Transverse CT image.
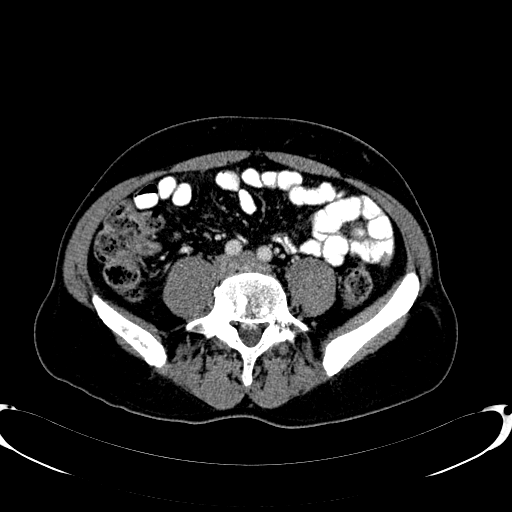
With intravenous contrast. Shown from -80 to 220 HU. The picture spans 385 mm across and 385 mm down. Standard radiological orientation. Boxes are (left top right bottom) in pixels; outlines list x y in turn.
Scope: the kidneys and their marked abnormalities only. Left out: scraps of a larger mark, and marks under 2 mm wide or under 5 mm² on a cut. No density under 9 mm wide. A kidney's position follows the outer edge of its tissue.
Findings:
This slice is roughly 3 cm below the level of the kidneys and shows no kidney.